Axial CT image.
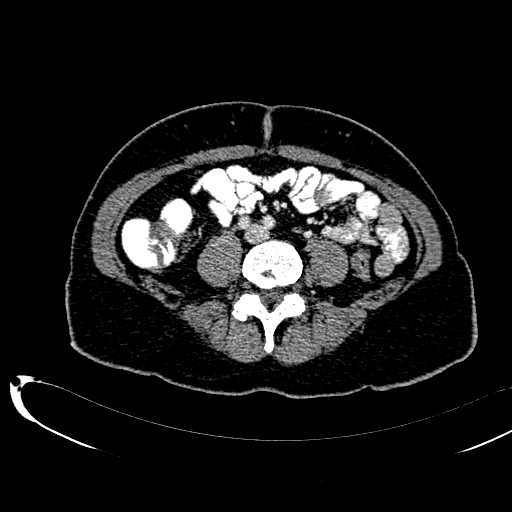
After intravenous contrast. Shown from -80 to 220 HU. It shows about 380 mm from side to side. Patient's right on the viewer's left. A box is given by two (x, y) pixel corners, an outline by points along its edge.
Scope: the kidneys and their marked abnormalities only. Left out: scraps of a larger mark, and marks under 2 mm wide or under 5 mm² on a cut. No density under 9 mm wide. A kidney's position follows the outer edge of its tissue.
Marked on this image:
This slice is less than 3 cm below the level of the kidneys and shows no kidney.